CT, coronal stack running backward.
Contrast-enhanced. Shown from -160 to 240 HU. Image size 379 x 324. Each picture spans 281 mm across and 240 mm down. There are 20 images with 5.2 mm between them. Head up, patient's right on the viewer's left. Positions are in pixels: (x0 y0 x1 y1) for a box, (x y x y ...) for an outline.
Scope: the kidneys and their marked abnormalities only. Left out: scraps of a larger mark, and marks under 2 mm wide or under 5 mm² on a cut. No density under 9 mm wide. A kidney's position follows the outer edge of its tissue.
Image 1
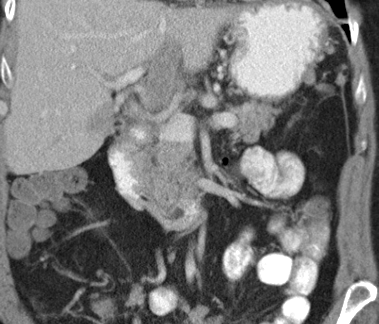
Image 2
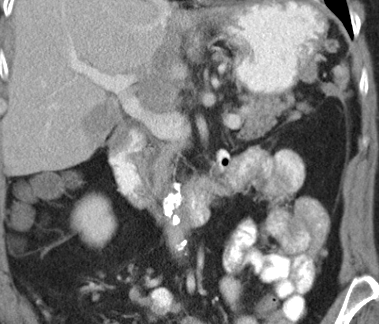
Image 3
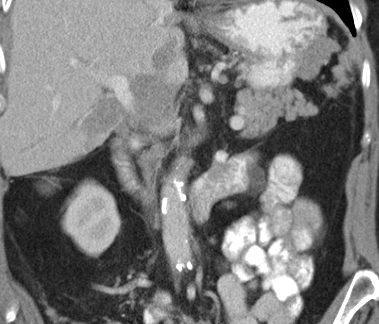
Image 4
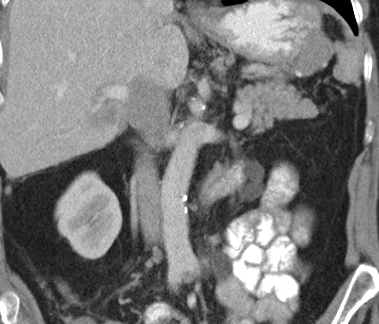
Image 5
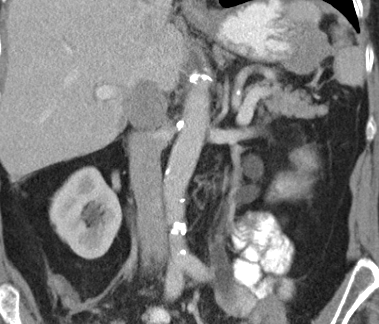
Right kidney: first seen on image 2. The left kidney comes into view on image 5. No lesion is marked on images 1 to 5.
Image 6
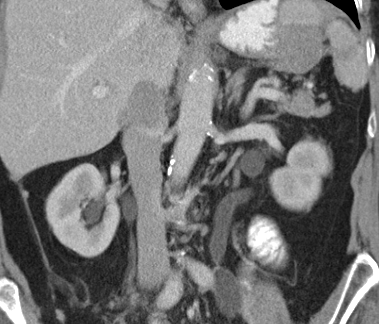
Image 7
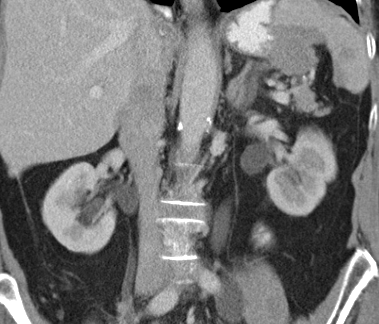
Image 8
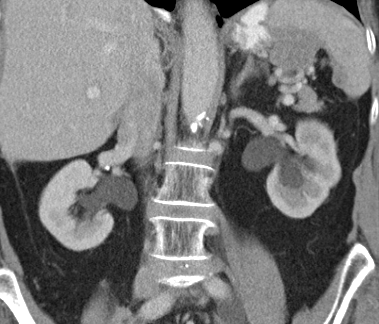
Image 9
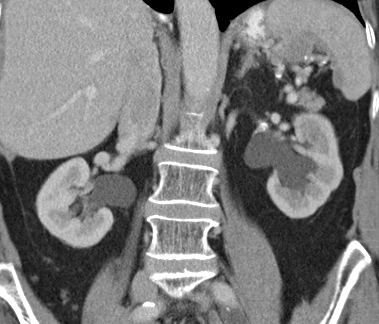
Image 9: right kidney (35 155 115 249) and left kidney (265 111 346 221). Images 6 to 9: no lesion recorded.
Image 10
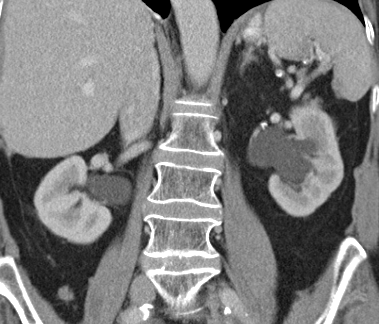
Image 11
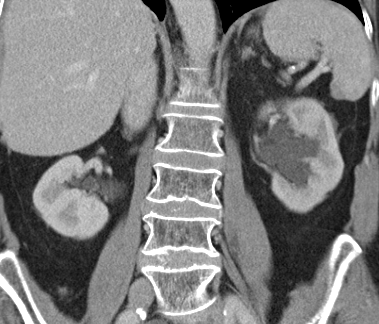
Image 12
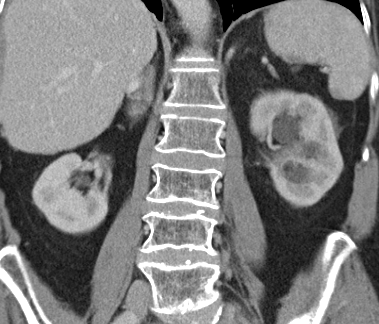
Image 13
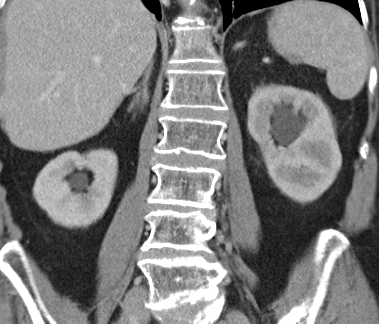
Image 10: right kidney (33 154 113 245) and left kidney (267 105 346 218). No lesion is marked on images 10 to 13.
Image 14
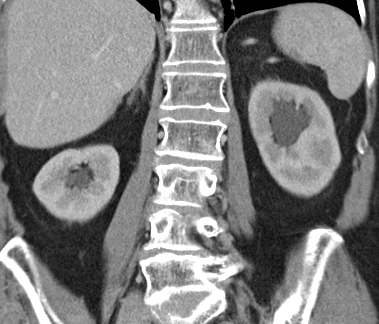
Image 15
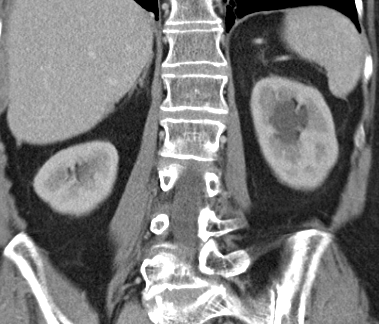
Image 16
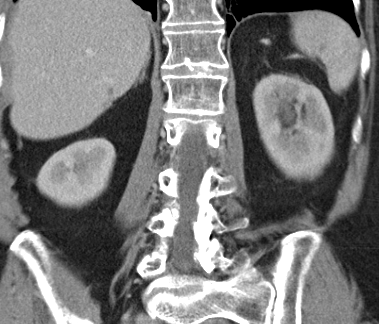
On image 15, right kidney (31 139 121 216) and left kidney (249 75 340 191). Images 14 to 16: no lesion recorded.
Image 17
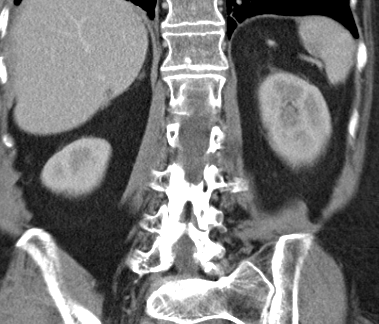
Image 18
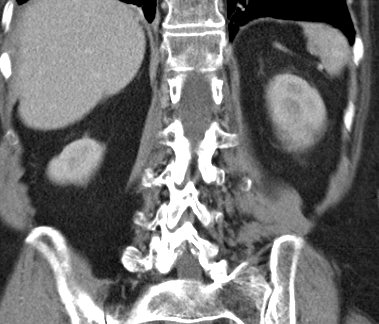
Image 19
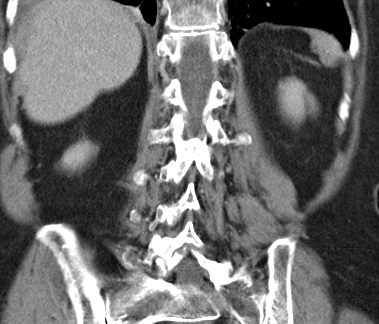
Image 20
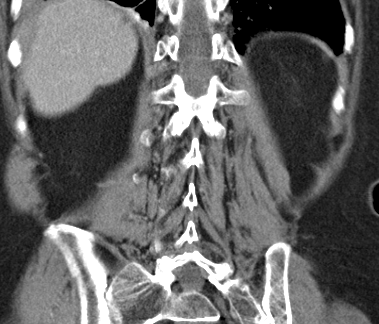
Image 19: right kidney (62 142 96 169) and left kidney (278 78 320 125). No lesion is marked on images 17 to 20. Left kidney: last seen on image 19. Right kidney: last seen on image 19.
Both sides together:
The right kidney has about 170 mL of tissue and no marked lesions.
The left kidney measures about 12 cm from pole to pole (tissue volume about 180 mL), with no marked lesions.